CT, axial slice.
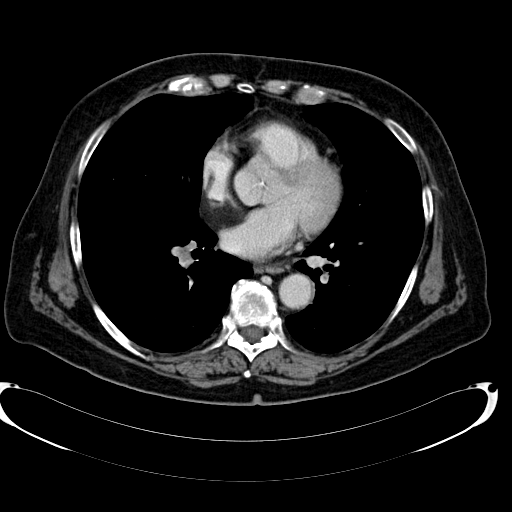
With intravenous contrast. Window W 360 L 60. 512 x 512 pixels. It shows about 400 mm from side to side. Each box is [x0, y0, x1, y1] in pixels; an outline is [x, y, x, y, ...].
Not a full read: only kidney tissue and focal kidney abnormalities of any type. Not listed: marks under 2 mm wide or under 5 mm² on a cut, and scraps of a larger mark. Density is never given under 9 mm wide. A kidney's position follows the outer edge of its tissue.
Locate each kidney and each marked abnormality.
This slice is roughly 12 cm above the level of the kidneys and shows no kidney.